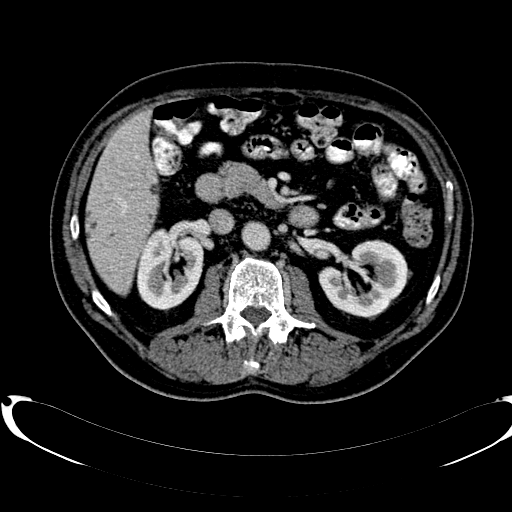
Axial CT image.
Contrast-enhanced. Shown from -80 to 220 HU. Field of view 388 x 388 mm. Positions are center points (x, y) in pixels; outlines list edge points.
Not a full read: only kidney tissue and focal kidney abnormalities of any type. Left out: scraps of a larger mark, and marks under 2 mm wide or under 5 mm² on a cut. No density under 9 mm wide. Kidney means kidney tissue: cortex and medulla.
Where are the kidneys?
Right kidney tissue: outline (160, 230) (165, 230) (168, 232) (172, 235) (174, 239) (174, 252) (168, 268) (168, 275) (173, 280) (176, 277) (177, 273) (182, 274) (185, 271) (184, 267) (186, 262) (183, 259) (183, 254) (181, 253) (181, 248) (179, 245) (181, 239) (197, 239) (202, 244) (203, 249) (203, 268) (197, 286) (181, 304) (167, 310) (161, 310) (150, 306) (141, 297) (139, 290) (140, 260) (141, 256) (143, 255) (145, 244) (148, 242) (150, 236) (154, 232). Left kidney tissue: outline (377, 240) (391, 244) (401, 253) (404, 257) (406, 267) (409, 270) (407, 273) (407, 275) (409, 278) (406, 280) (404, 289) (402, 290) (399, 296) (395, 299) (392, 299) (387, 309) (382, 311) (375, 317) (360, 317) (359, 315) (346, 313) (345, 311) (340, 310) (331, 304) (326, 294) (323, 292) (321, 283) (319, 282) (319, 272) (323, 268) (333, 267) (337, 271) (343, 273) (344, 282) (350, 291) (356, 294) (367, 292) (371, 287) (371, 286) (369, 285) (369, 280) (372, 280) (376, 276) (375, 268) (372, 265) (360, 265) (356, 263) (354, 257) (352, 256) (352, 251) (354, 250) (356, 245) (361, 244) (364, 241).
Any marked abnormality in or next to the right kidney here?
No. No focal abnormality is marked in the right kidney on this image.
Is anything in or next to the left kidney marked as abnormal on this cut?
Yes. Focal abnormality of the left kidney, posterolateral part, 6 by 5 mm, at center (393, 302). Left renal focal abnormality, at center (409, 274); seen only at its margin on this cut.